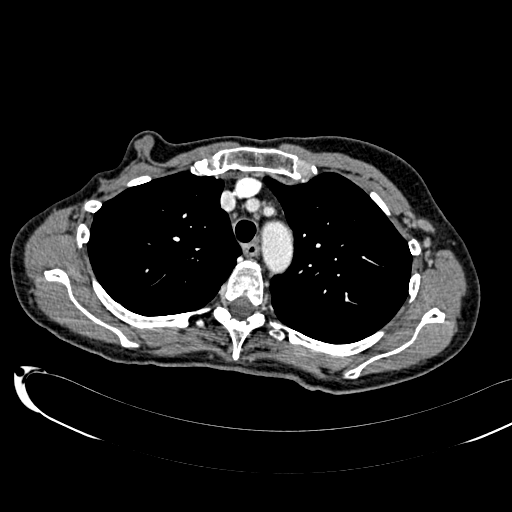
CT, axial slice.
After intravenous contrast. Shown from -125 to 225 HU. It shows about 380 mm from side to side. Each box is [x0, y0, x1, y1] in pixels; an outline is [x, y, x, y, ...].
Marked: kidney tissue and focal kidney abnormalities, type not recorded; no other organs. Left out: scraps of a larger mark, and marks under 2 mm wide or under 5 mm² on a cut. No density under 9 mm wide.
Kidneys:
The slice lies above the level of the kidneys, by about 18 cm; no kidney tissue is cut.